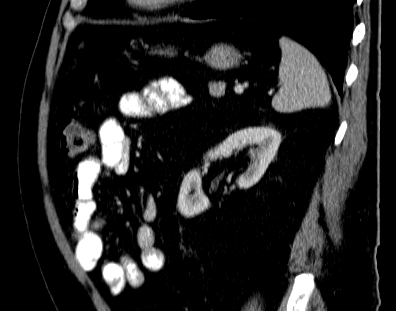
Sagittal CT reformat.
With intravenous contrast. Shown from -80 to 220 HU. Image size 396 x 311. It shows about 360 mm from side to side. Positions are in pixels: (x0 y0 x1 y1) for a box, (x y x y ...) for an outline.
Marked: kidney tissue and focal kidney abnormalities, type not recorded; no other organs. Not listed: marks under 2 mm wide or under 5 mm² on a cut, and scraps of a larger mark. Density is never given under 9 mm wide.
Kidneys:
Left kidney tissue: in two parts, outline (191 170 198 170 201 175 202 189 210 200 210 206 203 214 197 215 192 218 187 218 179 212 177 206 178 194 181 189 184 177) and outline (255 126 270 127 277 130 281 136 281 140 273 160 267 166 260 180 248 189 240 189 239 179 251 165 252 155 257 155 260 153 251 151 253 148 259 148 260 147 258 145 245 145 243 147 235 149 233 151 233 155 227 157 220 157 218 160 210 162 204 162 203 159 211 150 218 148 225 138 232 133 237 130 242 130 247 127).
No focal abnormality is marked in the left kidney on this image.